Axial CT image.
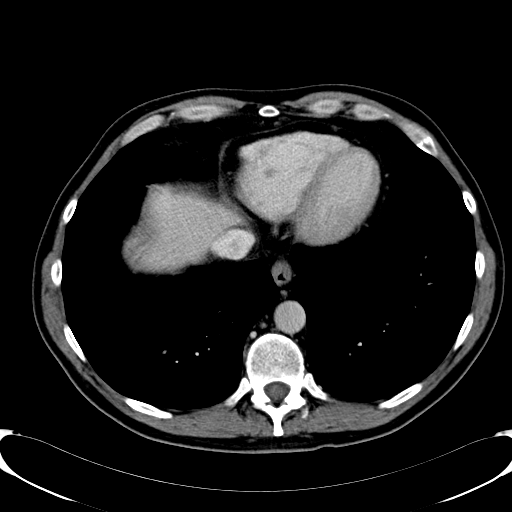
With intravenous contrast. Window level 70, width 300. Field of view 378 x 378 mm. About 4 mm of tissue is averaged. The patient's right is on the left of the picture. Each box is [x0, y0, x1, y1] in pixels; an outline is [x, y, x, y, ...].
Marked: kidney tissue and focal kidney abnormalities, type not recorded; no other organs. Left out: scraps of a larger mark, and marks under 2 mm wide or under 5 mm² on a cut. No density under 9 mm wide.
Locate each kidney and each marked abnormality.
This slice is about 6 cm above the level of the kidney and shows no kidney.